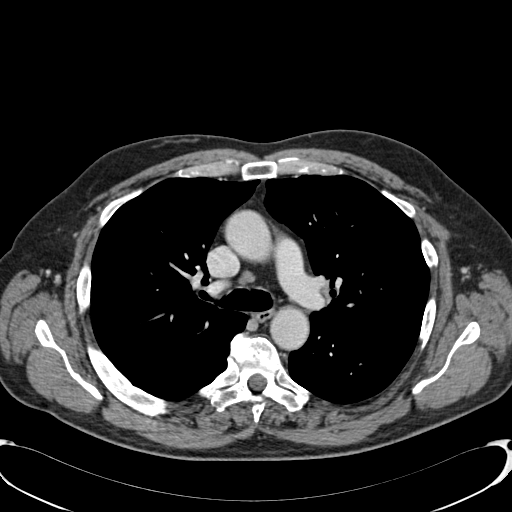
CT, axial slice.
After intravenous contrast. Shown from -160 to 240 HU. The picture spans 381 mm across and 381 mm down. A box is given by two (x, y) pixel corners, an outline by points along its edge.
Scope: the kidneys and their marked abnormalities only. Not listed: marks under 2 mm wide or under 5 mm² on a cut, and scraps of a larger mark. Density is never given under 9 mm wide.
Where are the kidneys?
No kidney is on this slice, which lies about 19 cm above the level of the kidneys.
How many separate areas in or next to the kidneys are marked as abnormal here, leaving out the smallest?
None.